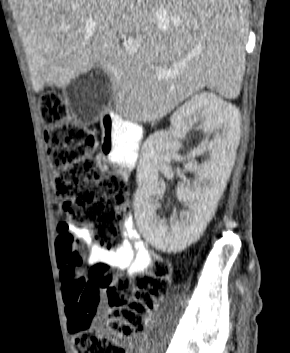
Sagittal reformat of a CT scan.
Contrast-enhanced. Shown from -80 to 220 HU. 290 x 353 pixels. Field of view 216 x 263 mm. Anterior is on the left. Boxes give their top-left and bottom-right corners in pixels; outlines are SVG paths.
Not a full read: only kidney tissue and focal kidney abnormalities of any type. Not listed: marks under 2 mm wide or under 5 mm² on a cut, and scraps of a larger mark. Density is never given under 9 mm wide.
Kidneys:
The right renal parenchyma is at x1=131 y1=91 x2=243 y2=254.
No focal abnormality is marked in the right kidney on this image.